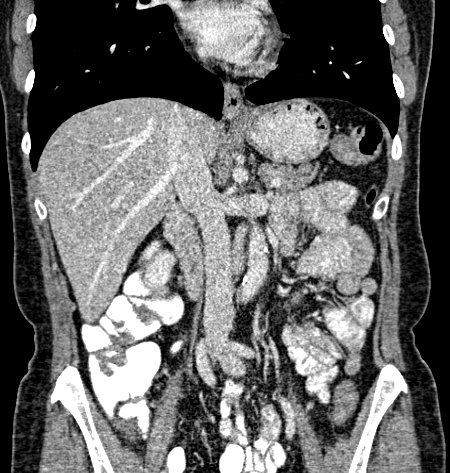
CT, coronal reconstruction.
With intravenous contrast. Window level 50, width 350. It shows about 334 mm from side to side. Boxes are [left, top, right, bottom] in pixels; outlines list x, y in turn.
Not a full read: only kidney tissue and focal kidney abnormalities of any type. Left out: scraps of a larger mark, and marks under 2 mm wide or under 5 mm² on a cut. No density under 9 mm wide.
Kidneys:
Right kidney tissue: outline [164, 253, 171, 253, 173, 255, 173, 265, 167, 280, 165, 282, 165, 285, 160, 288, 150, 286, 148, 284, 147, 279, 147, 270, 154, 259, 157, 256]. No left kidney on this image.
No focal abnormality is marked in the right kidney on this image.